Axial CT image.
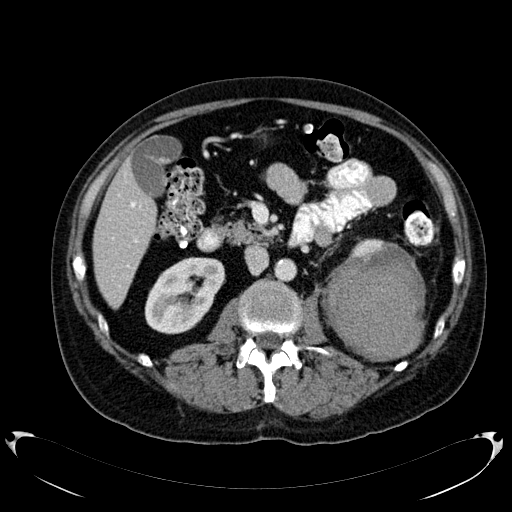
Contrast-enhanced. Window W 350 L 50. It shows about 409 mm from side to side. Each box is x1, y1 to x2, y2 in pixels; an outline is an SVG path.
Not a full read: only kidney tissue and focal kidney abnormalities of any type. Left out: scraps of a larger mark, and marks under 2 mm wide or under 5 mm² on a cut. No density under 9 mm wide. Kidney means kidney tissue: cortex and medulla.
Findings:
The right renal parenchyma is at x1=143 y1=256 x2=226 y2=336. Left kidney tissue: outline M368 239H378L384 241L385 245L379 251L374 252L371 254L362 256H349L357 245L364 240Z.
| Finding | Site and notes | Size | Density | Location |
|---|---|---|---|---|
| abnormality, right kidney | smaller than 5 mm in this plane | - | - | x1=158 y1=271 x2=164 y2=278 |
| abnormality, left kidney | - | 95 x 81 mm | attenuation near 55 HU, lower than the kidney tissue beside it (about 130 HU) | outline M385 243H394L399 245L414 262L422 285L424 280L425 307L422 311V337L416 348L400 358L394 360L390 359L385 362H380L360 355L344 344L345 342L328 320L324 305V296L326 285L330 276L348 256H361L370 254L378 251Z |